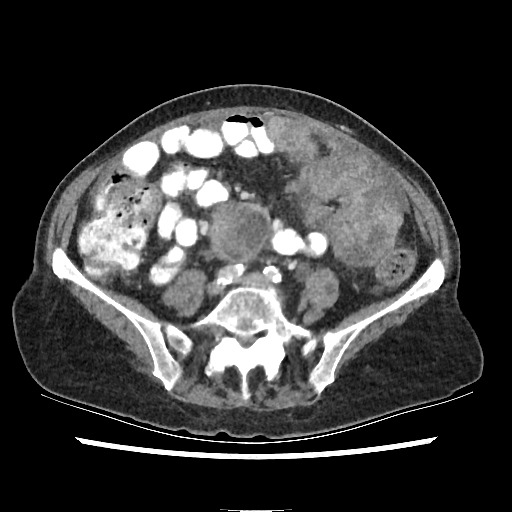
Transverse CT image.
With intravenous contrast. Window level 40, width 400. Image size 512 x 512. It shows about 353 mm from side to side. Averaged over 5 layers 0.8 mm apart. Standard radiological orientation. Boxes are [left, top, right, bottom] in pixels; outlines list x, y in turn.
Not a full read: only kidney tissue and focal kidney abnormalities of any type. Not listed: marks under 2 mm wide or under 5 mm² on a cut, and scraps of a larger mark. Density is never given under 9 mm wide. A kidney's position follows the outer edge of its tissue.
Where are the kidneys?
This slice is roughly 4 cm below the level of the kidneys and shows no kidney.
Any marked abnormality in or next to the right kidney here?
No.
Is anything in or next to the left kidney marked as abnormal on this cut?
No.